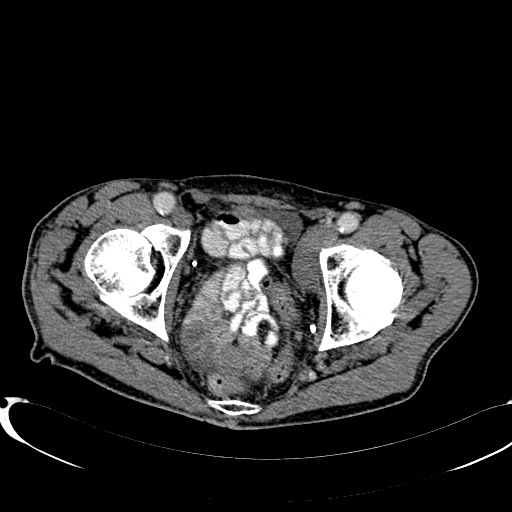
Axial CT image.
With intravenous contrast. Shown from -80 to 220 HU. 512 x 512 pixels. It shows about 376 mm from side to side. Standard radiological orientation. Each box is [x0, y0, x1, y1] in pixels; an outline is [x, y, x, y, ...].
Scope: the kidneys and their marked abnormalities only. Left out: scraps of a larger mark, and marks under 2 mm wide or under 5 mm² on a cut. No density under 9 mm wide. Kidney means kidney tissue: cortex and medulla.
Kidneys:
The slice lies below the level of the kidneys, by roughly 18 cm; no kidney tissue is cut.